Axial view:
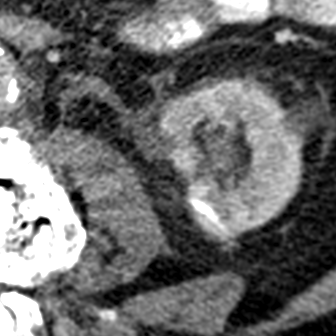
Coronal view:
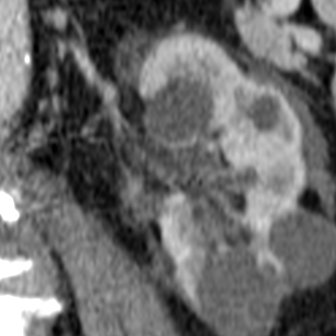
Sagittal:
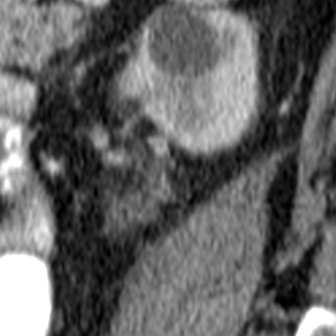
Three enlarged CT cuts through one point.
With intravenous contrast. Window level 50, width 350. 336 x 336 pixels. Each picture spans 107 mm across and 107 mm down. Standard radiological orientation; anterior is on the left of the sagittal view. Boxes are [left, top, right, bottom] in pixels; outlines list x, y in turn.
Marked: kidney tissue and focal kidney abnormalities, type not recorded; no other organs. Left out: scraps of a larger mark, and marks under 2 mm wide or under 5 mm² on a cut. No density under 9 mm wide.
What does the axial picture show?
Left kidney tissue: outline [206, 78, 255, 78, 261, 81, 278, 98, 278, 101, 282, 105, 294, 105, 294, 110, 289, 115, 289, 128, 293, 132, 311, 133, 305, 145, 305, 185, 302, 191, 269, 224, 264, 227, 258, 227, 253, 232, 236, 241, 205, 240, 197, 230, 188, 212, 186, 205, 186, 184, 194, 176, 209, 176, 222, 194, 229, 195, 245, 182, 248, 176, 248, 166, 251, 161, 251, 149, 245, 142, 240, 127, 238, 125, 236, 127, 206, 127, 196, 139, 202, 150, 201, 168, 190, 176, 179, 176, 172, 169, 172, 159, 170, 157, 172, 143, 161, 136, 161, 129, 158, 123, 159, 106, 162, 107, 164, 105, 165, 97, 173, 97, 195, 86].
| Finding and side | Description | Size on this cut | Attenuation | Position |
|---|---|---|---|---|
| lesion, left kidney | medial part | 1.8 x 1.0 cm | mean about 20 HU, near water density | [135, 109, 174, 161] |
| lesion, left kidney | only its edge is cut here | - | - | [287, 98, 326, 134] |
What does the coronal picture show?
Left kidney tissue: in two parts, outline [155, 30, 168, 33, 196, 34, 202, 38, 216, 39, 235, 61, 260, 85, 270, 86, 281, 91, 300, 91, 302, 93, 307, 112, 307, 123, 305, 126, 305, 160, 309, 175, 306, 178, 302, 191, 304, 198, 298, 201, 304, 204, 308, 211, 290, 213, 275, 219, 267, 235, 272, 252, 283, 266, 282, 279, 278, 279, 272, 267, 254, 253, 238, 250, 243, 239, 253, 228, 241, 207, 244, 202, 243, 198, 234, 191, 245, 189, 257, 181, 260, 177, 253, 169, 241, 171, 235, 176, 227, 175, 226, 163, 220, 148, 220, 138, 216, 135, 211, 138, 196, 137, 211, 117, 215, 107, 213, 95, 207, 80, 204, 77, 197, 76, 193, 72, 173, 72, 165, 84, 158, 90, 147, 106, 143, 98, 135, 94, 140, 88, 140, 74, 137, 70, 135, 57, 123, 40, 139, 33] and outline [174, 190, 189, 190, 191, 192, 189, 197, 191, 201, 199, 206, 203, 220, 210, 226, 210, 232, 214, 238, 210, 248, 212, 250, 217, 250, 223, 246, 232, 247, 232, 251, 225, 256, 201, 269, 194, 284, 195, 297, 191, 306, 184, 303, 167, 287, 168, 280, 177, 277, 177, 272, 172, 264, 171, 258, 167, 255, 161, 235, 161, 209, 163, 201].
| Finding and side | Description | Size on this cut | Attenuation | Position |
|---|---|---|---|---|
| lesion, left kidney | medial part | 1.5 x 1.0 cm | - | [133, 188, 170, 234] |
| lesion, left kidney | - | 0.8 x 0.6 cm | - | [146, 240, 173, 263] |
| lesion, left kidney | medial part | 2.3 x 2.0 cm | - | [146, 70, 217, 143] |
| lesion, left kidney | partly outside the picture | - | - | [190, 249, 287, 335] |
| lesion, left kidney | - | 0.8 x 0.5 cm | - | [233, 166, 263, 186] |
| lesion, left kidney | seen only at its margin on this cut | - | - | [247, 93, 282, 131] |
| lesion, left kidney | cut off by the picture's edge | - | - | [265, 210, 335, 291] |
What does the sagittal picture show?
Left kidney tissue: outline [206, 10, 237, 10, 253, 20, 259, 36, 260, 107, 241, 140, 240, 145, 228, 146, 205, 153, 192, 153, 180, 147, 148, 114, 139, 111, 136, 106, 125, 98, 124, 77, 128, 55, 125, 41, 145, 18, 151, 15, 149, 47, 155, 64, 164, 72, 188, 79, 209, 75, 221, 60, 222, 54, 211, 27, 203, 18, 203, 12].
| Finding and side | Description | Size on this cut | Attenuation | Position |
|---|---|---|---|---|
| lesion, left kidney | lower third; on this cut it lies apart from the kidney tissue, which it reaches on other slices | 1.8 x 1.2 cm | - | [101, 192, 159, 238] |
| lesion, left kidney | upper third | 3.0 x 2.8 cm | - | [146, 0, 231, 82] |
The lesion at [135, 109, 174, 161] (axial), [133, 188, 170, 234] (coronal) and [101, 192, 159, 238] (sagittal) is one and the same: left kidney, medial lower third, 11 mm wide, 17 mm deep and 13 mm tall on these cuts.